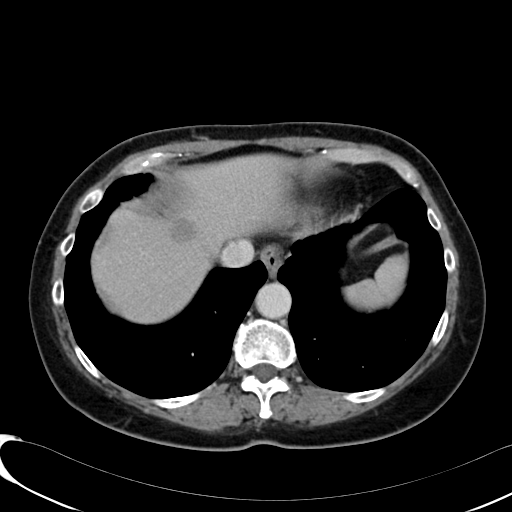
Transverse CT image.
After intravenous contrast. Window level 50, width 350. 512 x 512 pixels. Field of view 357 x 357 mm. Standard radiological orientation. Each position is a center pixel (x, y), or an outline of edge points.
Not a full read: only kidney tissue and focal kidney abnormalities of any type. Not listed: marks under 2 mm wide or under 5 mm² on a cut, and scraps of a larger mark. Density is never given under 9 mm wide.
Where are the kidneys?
No kidney is on this slice, which lies about 4 cm above the level of the kidneys.
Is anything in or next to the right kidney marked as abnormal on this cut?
No.
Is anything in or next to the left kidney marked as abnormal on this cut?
No.